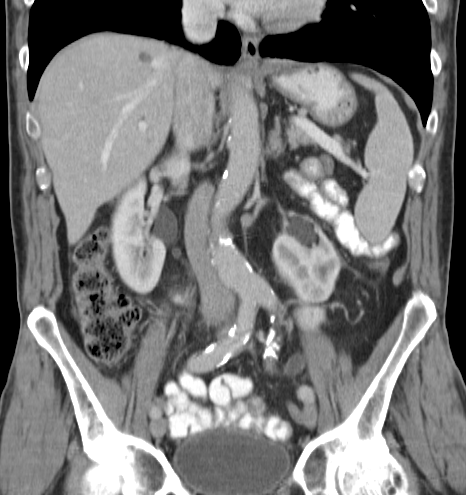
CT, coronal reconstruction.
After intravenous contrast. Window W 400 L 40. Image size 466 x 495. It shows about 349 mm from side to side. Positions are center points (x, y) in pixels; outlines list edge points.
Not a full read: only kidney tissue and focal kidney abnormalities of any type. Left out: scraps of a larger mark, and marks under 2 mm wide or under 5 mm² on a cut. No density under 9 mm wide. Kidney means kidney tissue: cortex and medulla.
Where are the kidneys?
Right kidney tissue: in two parts, outline (139, 180) (144, 180) (146, 185) (146, 190) (143, 196) (144, 227) (148, 227) (150, 229) (150, 235) (152, 237) (158, 237) (163, 239) (164, 245) (166, 247) (166, 255) (164, 258) (164, 264) (160, 274) (159, 281) (155, 287) (146, 295) (137, 294) (123, 281) (116, 265) (115, 253) (111, 239) (113, 221) (119, 202) (124, 194) and outline (172, 158) (187, 158) (189, 160) (190, 170) (187, 177) (185, 187) (182, 187) (179, 183) (174, 181) (166, 173) (168, 164). Left kidney tissue: outline (315, 223) (332, 243) (335, 251) (340, 255) (342, 266) (340, 273) (335, 279) (335, 288) (333, 293) (328, 303) (322, 308) (325, 319) (317, 325) (308, 327) (301, 323) (298, 319) (297, 306) (294, 299) (278, 274) (276, 264) (274, 261) (274, 243) (278, 234) (283, 231) (294, 234) (301, 241) (299, 243) (302, 246) (307, 247) (316, 241) (316, 233) (313, 228).
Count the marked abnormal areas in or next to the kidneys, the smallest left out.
None to list on this cut.
No focal abnormality is marked in the right kidney on this image.